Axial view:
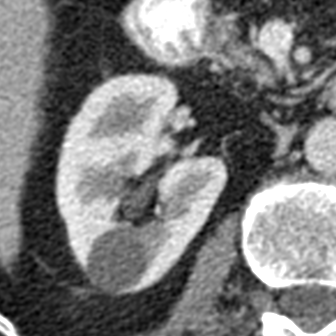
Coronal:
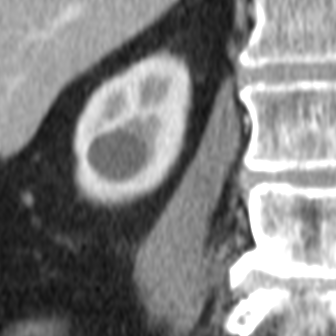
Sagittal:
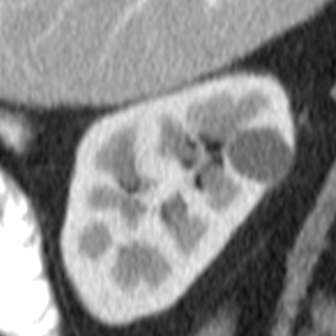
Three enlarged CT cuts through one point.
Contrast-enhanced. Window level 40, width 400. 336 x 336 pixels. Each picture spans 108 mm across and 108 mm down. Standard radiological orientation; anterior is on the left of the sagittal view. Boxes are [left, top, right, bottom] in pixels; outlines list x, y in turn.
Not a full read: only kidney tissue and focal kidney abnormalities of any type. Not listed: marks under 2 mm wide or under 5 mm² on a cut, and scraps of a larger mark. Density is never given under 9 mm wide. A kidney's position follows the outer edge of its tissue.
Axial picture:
Right kidney tissue: in two parts, outline [127, 75, 154, 75, 163, 78, 173, 85, 177, 98, 173, 109, 157, 130, 140, 170, 131, 176, 120, 197, 120, 215, 122, 222, 112, 230, 108, 230, 100, 235, 92, 246, 88, 256, 90, 273, 86, 274, 76, 259, 74, 251, 69, 247, 67, 227, 58, 204, 58, 168, 60, 166, 60, 157, 62, 155, 62, 148, 65, 143, 67, 131, 74, 117, 90, 99, 108, 83, 114, 82, 116, 78, 122, 78] and outline [203, 158, 212, 161, 221, 161, 226, 164, 226, 185, 219, 192, 214, 206, 210, 208, 203, 229, 191, 243, 191, 246, 175, 261, 173, 266, 158, 283, 146, 290, 132, 292, 131, 287, 138, 282, 150, 265, 150, 255, 141, 241, 141, 233, 138, 225, 146, 223, 150, 219, 154, 210, 154, 195, 159, 182, 164, 178, 166, 168, 183, 163, 190, 165], cut through its interpolar region.
- 24 mm focal lesion of the right kidney, posterior part, at [86, 219, 152, 296]; mean about 15 HU, close to water in density.
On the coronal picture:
Right kidney tissue: [72, 45, 195, 205].
- The right kidney has a focal lesion of 20 mm, at [87, 126, 151, 185].
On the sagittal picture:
Right kidney tissue: outline [227, 71, 257, 72, 280, 83, 286, 88, 294, 125, 293, 149, 288, 149, 281, 137, 272, 129, 268, 128, 251, 129, 234, 138, 226, 150, 226, 154, 232, 167, 239, 174, 246, 175, 251, 179, 267, 185, 267, 191, 256, 204, 250, 216, 193, 280, 170, 309, 161, 310, 156, 314, 147, 315, 143, 318, 134, 319, 122, 324, 106, 323, 89, 308, 84, 297, 78, 290, 70, 270, 64, 262, 63, 235, 67, 209, 76, 172, 78, 153, 89, 130, 93, 124, 105, 114, 147, 99, 164, 95, 204, 78].
The right kidney has a focal lesion of 21 mm, posterior part, at [224, 126, 293, 186].
The focal lesion at [86, 219, 152, 296] (axial), [87, 126, 151, 185] (coronal) and [224, 126, 293, 186] (sagittal) is one and the same: right kidney, posterior part, at the junction of the interpolar region and upper pole, 20 mm wide, 24 mm deep and 18 mm tall on these cuts.